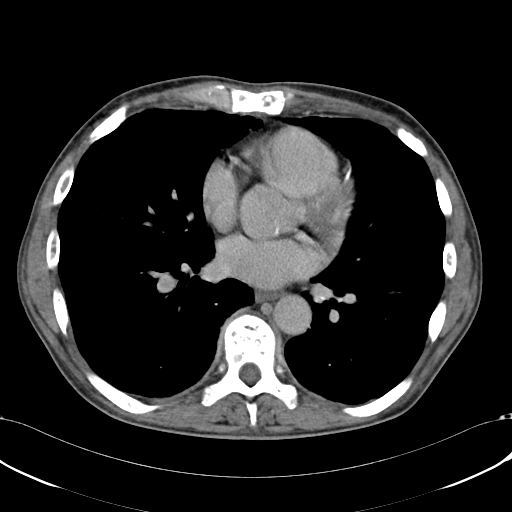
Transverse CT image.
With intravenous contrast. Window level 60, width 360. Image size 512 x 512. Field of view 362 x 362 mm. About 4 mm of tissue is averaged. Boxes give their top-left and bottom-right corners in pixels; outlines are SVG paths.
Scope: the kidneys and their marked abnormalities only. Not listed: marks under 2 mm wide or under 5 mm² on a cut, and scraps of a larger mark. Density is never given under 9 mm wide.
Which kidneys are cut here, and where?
This slice is about 11 cm above the level of the kidneys and shows no kidney.
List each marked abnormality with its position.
None.